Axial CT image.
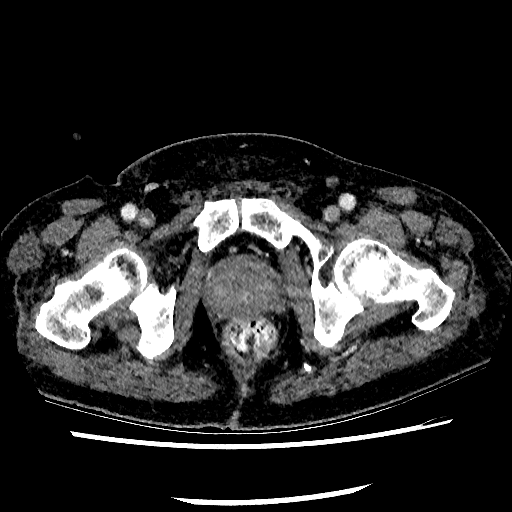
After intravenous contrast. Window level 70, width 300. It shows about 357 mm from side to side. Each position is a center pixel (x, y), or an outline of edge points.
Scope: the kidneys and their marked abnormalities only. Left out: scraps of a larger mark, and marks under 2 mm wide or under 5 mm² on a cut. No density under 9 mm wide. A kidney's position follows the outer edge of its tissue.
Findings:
The slice lies below the level of the kidneys, by roughly 13 cm; no kidney tissue is cut.